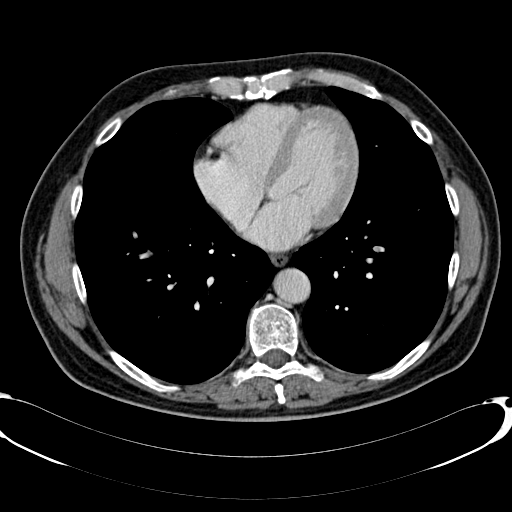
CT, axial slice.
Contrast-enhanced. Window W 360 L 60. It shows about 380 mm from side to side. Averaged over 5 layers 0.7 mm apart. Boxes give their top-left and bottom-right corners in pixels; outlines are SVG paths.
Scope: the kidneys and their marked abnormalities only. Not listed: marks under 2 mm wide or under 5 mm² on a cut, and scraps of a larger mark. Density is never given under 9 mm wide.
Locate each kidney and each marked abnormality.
This slice is roughly 7 cm above the level of the kidneys and shows no kidney.